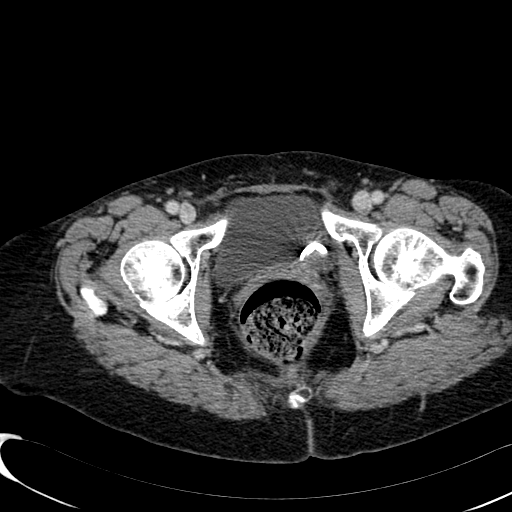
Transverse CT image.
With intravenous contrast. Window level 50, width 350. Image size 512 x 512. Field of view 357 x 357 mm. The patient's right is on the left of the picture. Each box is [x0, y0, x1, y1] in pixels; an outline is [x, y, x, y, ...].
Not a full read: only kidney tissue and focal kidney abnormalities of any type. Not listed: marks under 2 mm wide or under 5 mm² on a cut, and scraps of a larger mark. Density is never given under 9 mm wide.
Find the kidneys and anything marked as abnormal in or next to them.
This slice is roughly 17 cm below the level of the kidneys and shows no kidney.